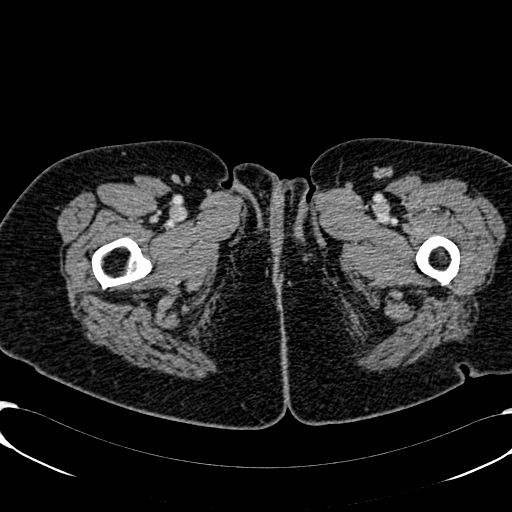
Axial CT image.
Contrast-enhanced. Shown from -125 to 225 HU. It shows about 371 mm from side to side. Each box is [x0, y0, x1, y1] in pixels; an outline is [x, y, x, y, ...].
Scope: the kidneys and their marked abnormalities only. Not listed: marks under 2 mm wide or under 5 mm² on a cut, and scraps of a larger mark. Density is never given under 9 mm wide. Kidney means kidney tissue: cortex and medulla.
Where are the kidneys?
The slice lies below the level of the kidneys, by roughly 24 cm; no kidney tissue is cut.
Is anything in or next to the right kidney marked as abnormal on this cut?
No.
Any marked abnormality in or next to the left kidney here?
No.